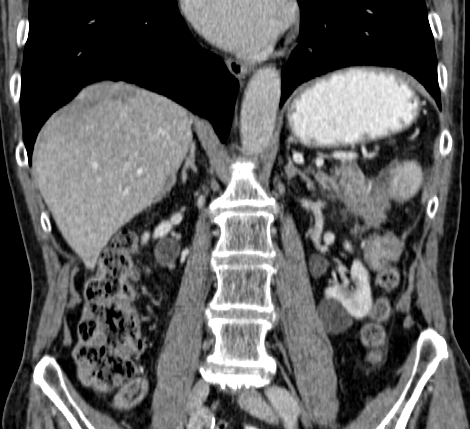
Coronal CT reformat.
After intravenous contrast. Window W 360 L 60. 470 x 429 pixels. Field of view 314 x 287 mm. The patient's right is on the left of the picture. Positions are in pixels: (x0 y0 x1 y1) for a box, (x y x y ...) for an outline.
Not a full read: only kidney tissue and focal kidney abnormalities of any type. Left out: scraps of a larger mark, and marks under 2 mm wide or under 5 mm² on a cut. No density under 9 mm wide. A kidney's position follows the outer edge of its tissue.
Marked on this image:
The right kidney is not seen on this cut. Left kidney tissue: outline (357 261 367 270 368 279 370 281 371 299 373 302 371 308 372 311 370 314 365 314 360 319 352 319 352 316 336 299 327 299 326 294 328 288 334 287 336 283 339 283 343 279 350 277 350 270 352 268 353 263).
[{"finding": "focal abnormality", "kidney": "left", "site": "medial lower pole", "size": "2.6 x 2.1 cm", "density": "average density 5 HU, close to water in density", "location": "(315 296 354 336)"}]